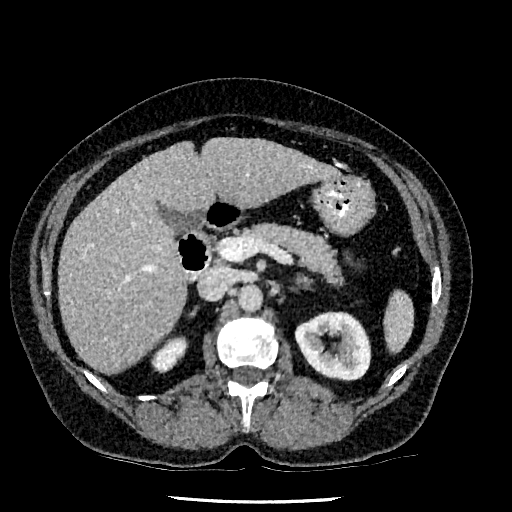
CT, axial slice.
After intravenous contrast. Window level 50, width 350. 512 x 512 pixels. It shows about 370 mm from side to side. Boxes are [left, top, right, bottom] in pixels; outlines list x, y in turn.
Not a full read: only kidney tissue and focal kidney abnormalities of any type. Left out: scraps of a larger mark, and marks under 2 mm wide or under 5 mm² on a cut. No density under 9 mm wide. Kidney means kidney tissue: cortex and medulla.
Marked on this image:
Right kidney tissue: [151, 336, 188, 373]; the slice crosses its upper pole. Left kidney tissue: [293, 311, 373, 382].
No focal abnormality is marked in either kidney on this image.